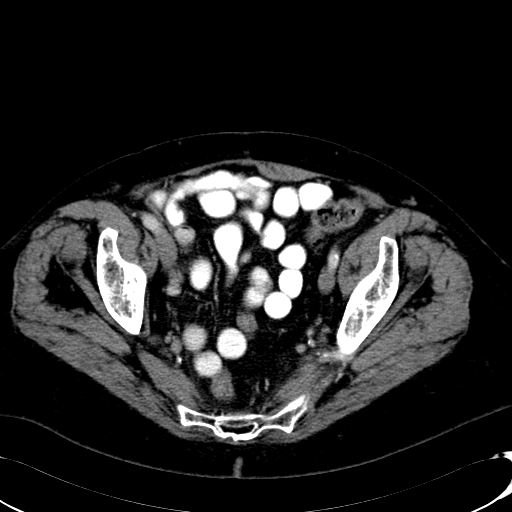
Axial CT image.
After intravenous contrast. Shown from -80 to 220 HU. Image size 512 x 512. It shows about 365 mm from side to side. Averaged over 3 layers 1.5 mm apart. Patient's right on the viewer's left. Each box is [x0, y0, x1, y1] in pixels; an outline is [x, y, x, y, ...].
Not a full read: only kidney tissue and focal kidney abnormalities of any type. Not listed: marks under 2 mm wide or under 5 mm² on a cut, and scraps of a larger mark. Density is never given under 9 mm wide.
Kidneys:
This slice is roughly 10 cm below the level of the kidneys and shows no kidney.